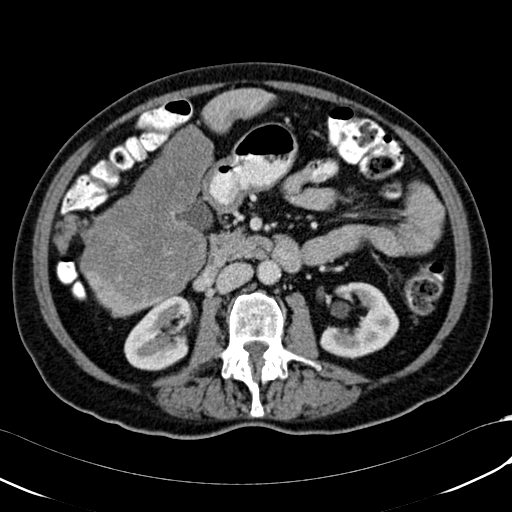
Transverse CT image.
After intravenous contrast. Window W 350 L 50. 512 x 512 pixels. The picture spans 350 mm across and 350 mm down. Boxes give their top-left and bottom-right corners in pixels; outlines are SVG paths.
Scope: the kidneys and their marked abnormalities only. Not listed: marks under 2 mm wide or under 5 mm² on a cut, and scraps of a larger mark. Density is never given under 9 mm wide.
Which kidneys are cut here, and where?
Right kidney x1=123 y1=294 x2=190 y2=371. The left renal parenchyma is at x1=319 y1=281 x2=401 y2=358.
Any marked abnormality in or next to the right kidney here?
No. The right kidney shows no marked lesion here.
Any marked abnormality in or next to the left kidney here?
No. The left kidney shows no marked lesion here.